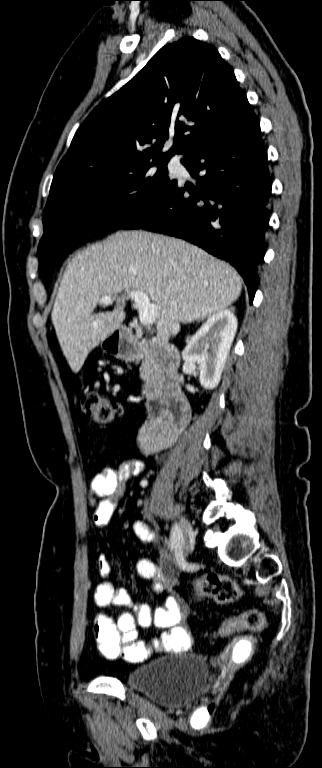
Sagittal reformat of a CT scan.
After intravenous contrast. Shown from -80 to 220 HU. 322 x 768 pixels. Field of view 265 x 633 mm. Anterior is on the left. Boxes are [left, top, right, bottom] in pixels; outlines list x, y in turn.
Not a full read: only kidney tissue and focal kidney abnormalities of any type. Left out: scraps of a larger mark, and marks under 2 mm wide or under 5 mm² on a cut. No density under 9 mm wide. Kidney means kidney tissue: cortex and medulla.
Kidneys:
Right kidney tissue: [180, 307, 239, 391].
The right kidney shows no marked focal lesion here.